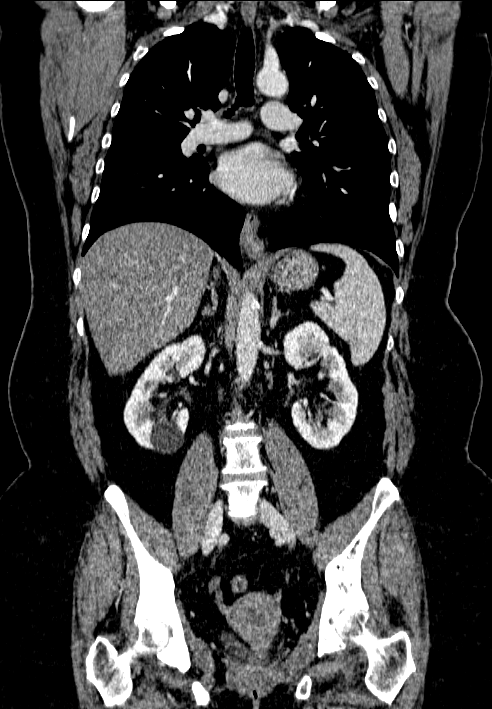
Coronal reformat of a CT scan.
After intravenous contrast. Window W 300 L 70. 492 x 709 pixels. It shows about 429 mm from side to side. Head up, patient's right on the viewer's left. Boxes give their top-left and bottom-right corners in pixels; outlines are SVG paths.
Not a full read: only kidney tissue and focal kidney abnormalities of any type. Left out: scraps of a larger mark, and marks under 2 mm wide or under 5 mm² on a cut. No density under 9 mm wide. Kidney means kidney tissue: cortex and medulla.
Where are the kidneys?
Right kidney tissue: in two parts, outline M189 336H200L203 339L205 344V355L203 363L197 370L193 372H185V370L182 367L175 366L166 373L164 379L159 383L158 388L150 399V414L155 421L151 428V441L153 449L148 448L146 446H143L134 438L126 425L125 408L127 401L134 390L137 380L141 376L145 368L150 364L153 358L166 346H170L174 343H180L184 339H187Z and outline M180 408H187L188 410V424L184 432L176 423L173 422V413Z. The left renal parenchyma is at x1=281 y1=320 x2=360 y2=451.
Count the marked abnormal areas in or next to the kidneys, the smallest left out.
Three.
- Abnormality of the right kidney, mid portion, 8 x 5 mm, at x1=144 y1=380 x2=151 y2=391.
- 32 x 31 mm abnormality of the right kidney, medial lower pole, at x1=150 y1=419 x2=185 y2=456; about 10 HU inside, darker than the nearby kidney tissue (about 165 HU).
- Marked area at the sinus of the left kidney, at x1=303 y1=374 x2=315 y2=380; only its edge is cut here; lesion or part of the collecting system, not told apart.